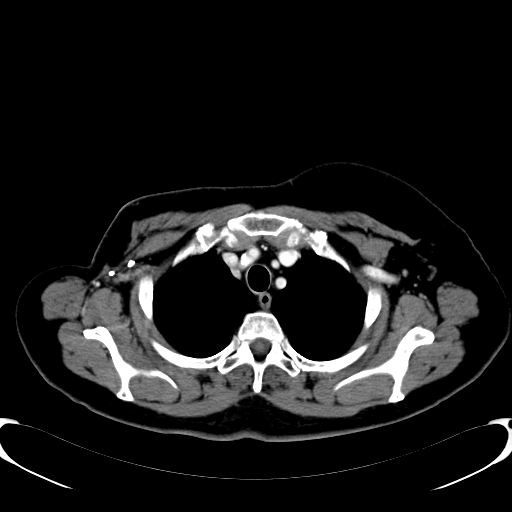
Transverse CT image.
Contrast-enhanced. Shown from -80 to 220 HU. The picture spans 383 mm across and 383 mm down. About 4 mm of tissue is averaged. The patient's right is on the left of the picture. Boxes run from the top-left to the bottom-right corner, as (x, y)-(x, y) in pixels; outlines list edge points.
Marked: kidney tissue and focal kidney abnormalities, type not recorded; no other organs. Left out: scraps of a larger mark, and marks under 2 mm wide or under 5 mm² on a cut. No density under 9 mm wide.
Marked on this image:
The slice lies above the level of the kidneys, by about 24 cm; no kidney tissue is cut.